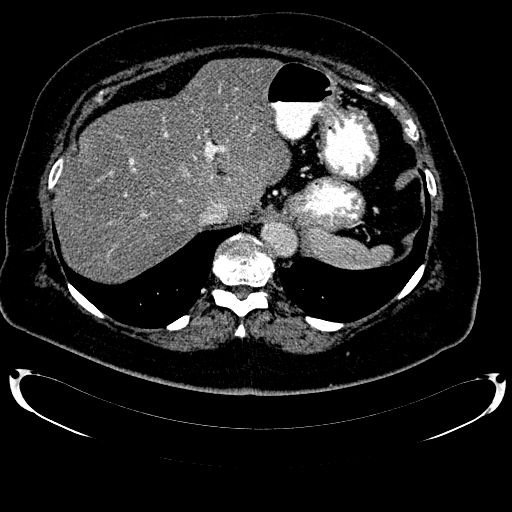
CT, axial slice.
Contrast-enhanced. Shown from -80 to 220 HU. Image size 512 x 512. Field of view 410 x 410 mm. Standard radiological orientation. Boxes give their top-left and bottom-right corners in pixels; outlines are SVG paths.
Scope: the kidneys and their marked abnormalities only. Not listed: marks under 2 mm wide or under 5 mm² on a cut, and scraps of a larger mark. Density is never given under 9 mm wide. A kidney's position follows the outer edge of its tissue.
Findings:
The slice lies above the level of the kidney, by roughly 6 cm; no kidney tissue is cut.